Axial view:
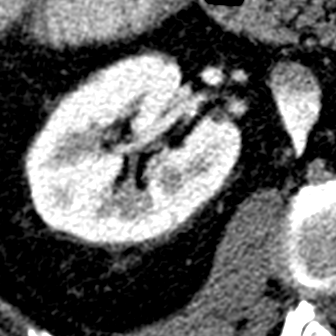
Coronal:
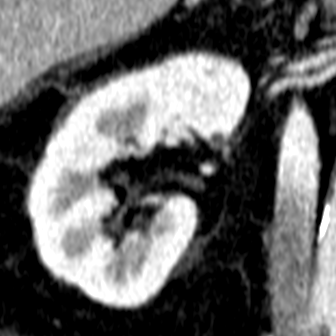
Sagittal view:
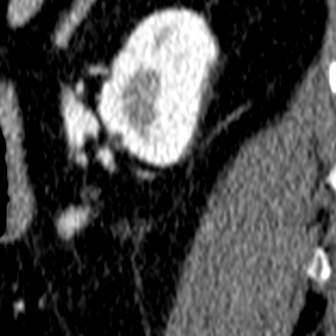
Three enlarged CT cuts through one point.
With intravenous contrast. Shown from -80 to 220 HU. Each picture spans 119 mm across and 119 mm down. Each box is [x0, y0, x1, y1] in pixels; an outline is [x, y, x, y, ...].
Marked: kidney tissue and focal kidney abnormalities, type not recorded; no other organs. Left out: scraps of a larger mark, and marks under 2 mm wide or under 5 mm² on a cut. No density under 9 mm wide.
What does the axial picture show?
Right kidney tissue: [23, 52, 245, 246]; the slice crosses its mid portion.
The right kidney has a lesion of 7 by 6 mm, medial part, at [207, 105, 230, 124].
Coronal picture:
Right kidney [26, 51, 252, 310].
Lesion of the right kidney, medial mid portion, 6 by 4 mm, at [208, 131, 228, 147].
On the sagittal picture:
Right kidney tissue: in two parts, [58, 207, 90, 238] and outline [172, 7, 187, 7, 196, 11, 200, 15, 215, 42, 215, 59, 203, 85, 197, 119, 194, 123, 188, 145, 178, 161, 165, 166, 156, 166, 151, 163, 144, 163, 130, 154, 122, 143, 122, 136, 120, 134, 111, 133, 108, 130, 99, 111, 99, 100, 103, 84, 109, 77, 112, 67, 138, 28, 145, 20, 151, 18, 157, 12].
6 by 4 mm lesion of the right kidney, anterior mid portion, at [106, 131, 124, 148].
Axial [207, 105, 230, 124], coronal [208, 131, 228, 147] and sagittal [106, 131, 124, 148] show the same lesion: right kidney, medial mid portion, transverse 7 mm, AP 5 mm, craniocaudal 5 mm.